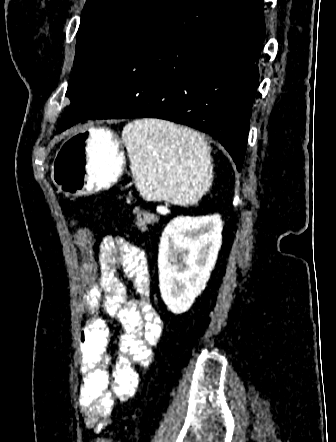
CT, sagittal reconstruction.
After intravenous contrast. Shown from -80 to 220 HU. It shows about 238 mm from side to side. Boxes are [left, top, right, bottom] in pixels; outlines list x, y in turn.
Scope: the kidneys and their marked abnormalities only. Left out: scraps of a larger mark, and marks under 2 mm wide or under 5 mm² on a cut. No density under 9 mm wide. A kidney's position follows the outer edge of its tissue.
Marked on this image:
Left kidney tissue: [156, 212, 224, 314].
The left kidney shows no marked focal abnormality here.